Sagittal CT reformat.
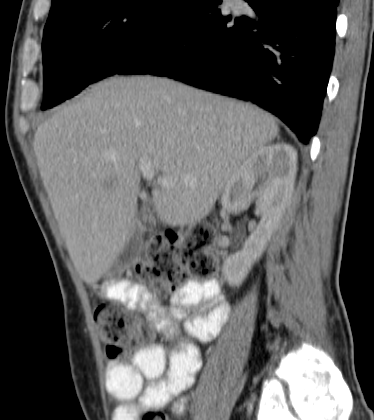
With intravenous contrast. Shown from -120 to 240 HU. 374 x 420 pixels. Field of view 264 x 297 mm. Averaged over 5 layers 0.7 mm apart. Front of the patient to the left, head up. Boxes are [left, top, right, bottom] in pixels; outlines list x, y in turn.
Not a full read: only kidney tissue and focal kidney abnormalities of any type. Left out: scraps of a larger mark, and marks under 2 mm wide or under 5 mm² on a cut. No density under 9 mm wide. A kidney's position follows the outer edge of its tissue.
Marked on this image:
Right kidney tissue: outline [276, 142, 288, 142, 298, 151, 296, 177, 293, 185, 292, 203, 279, 229, 266, 247, 263, 255, 253, 265, 246, 275, 241, 286, 234, 288, 229, 286, 221, 266, 223, 262, 231, 255, 240, 250, 246, 239, 258, 226, 263, 215, 263, 213, 257, 212, 255, 198, 251, 198, 250, 206, 248, 208, 243, 209, 241, 212, 226, 211, 222, 207, 221, 197, 234, 172, 257, 150].
No focal lesion is recorded in the right kidney on this cut.